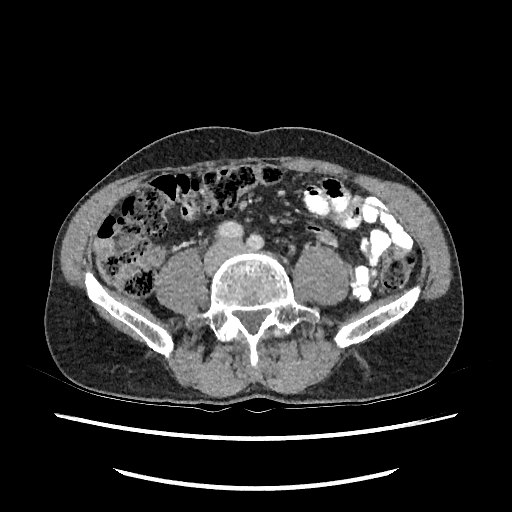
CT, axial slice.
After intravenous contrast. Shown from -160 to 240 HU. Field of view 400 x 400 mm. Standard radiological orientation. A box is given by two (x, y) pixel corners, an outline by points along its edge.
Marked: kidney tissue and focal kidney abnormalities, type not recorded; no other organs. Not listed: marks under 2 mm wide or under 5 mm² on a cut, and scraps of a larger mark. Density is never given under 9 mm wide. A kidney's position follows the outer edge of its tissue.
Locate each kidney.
This slice is about 4 cm below the level of the kidneys and shows no kidney.
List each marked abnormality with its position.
None.